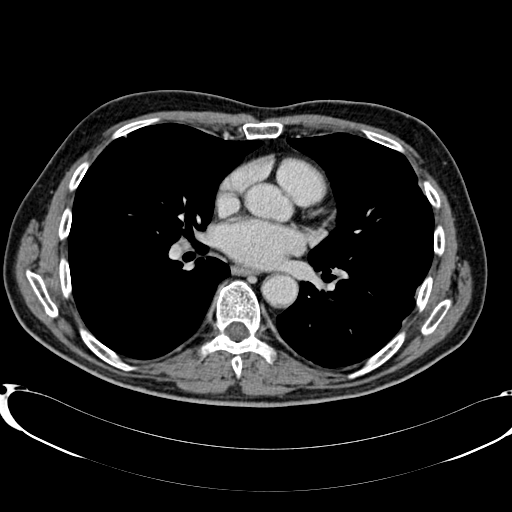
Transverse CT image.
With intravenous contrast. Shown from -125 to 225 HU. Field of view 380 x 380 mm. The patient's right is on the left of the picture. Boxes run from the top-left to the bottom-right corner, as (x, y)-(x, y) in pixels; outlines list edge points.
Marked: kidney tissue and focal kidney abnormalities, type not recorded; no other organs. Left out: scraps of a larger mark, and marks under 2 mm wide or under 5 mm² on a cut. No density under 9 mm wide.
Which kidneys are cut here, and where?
This slice is about 17 cm above the level of the kidney and shows no kidney.
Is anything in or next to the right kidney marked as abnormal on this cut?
No.
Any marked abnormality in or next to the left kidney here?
No.